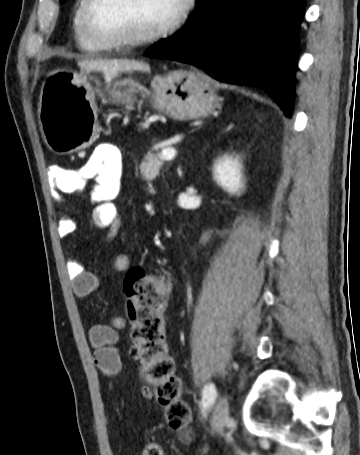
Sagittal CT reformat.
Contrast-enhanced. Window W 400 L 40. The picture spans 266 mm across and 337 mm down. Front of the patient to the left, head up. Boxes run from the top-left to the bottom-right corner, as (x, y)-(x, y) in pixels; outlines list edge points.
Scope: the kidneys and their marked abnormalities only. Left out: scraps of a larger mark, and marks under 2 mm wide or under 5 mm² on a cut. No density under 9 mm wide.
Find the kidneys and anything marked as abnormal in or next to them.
Left kidney tissue: outline (222, 157) (235, 158) (239, 161) (241, 166) (243, 187) (242, 190) (237, 194) (232, 194) (218, 185) (214, 178) (214, 164) (218, 159).
No focal abnormality is recorded in the left kidney on this cut.